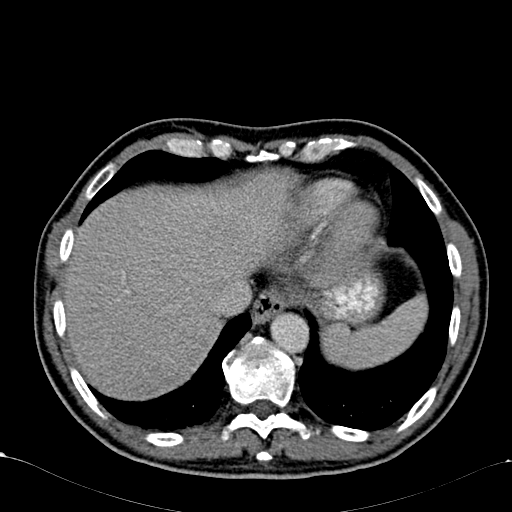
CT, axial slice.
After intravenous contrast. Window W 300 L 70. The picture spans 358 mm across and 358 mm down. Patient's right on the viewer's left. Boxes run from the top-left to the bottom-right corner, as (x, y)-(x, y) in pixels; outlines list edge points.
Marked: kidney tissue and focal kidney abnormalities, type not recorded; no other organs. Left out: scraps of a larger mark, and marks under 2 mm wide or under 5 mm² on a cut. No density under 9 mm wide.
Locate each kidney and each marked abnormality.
This slice is roughly 5 cm above the level of the kidney and shows no kidney.